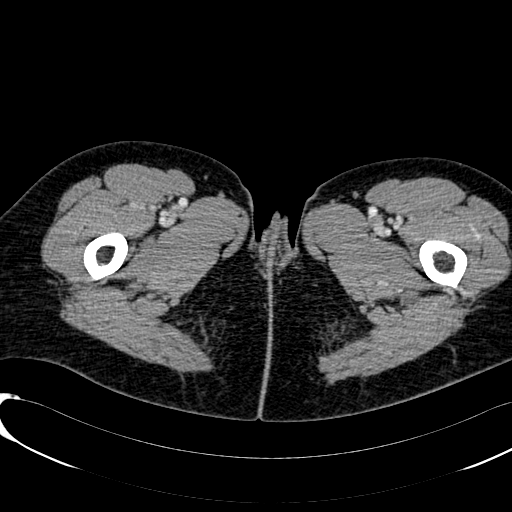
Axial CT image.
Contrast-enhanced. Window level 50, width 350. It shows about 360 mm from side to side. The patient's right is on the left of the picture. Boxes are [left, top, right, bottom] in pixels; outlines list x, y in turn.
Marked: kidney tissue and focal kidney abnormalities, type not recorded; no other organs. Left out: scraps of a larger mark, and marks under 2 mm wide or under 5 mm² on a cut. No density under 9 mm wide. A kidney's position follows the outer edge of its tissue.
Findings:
This slice is roughly 24 cm below the level of the kidneys and shows no kidney.